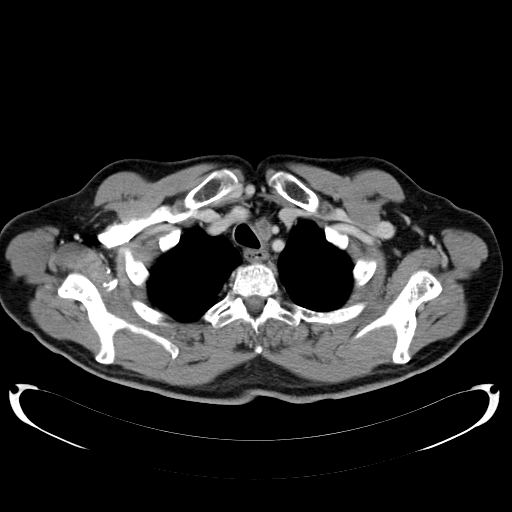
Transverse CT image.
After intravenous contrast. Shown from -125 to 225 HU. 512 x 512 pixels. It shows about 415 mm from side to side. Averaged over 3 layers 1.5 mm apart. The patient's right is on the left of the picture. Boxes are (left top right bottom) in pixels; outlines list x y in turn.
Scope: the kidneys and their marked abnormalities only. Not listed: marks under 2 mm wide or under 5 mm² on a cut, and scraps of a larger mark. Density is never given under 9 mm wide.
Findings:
This slice is roughly 22 cm above the level of the kidneys and shows no kidney.